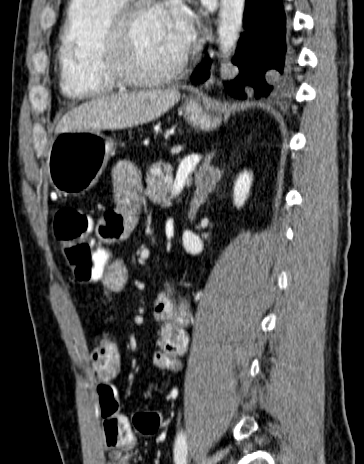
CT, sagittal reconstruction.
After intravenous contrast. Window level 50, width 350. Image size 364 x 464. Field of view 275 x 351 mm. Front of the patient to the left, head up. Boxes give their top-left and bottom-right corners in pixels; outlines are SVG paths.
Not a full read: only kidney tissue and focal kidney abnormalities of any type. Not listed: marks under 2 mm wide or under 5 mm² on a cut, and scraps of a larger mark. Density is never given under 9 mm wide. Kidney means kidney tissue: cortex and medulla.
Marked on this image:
Left kidney tissue: outline M243 171H249L251 173L253 180L251 182L249 196L246 199L245 204L241 208H237L235 206L233 200L234 185L239 173H241Z.
No focal abnormality is marked in the left kidney on this image.